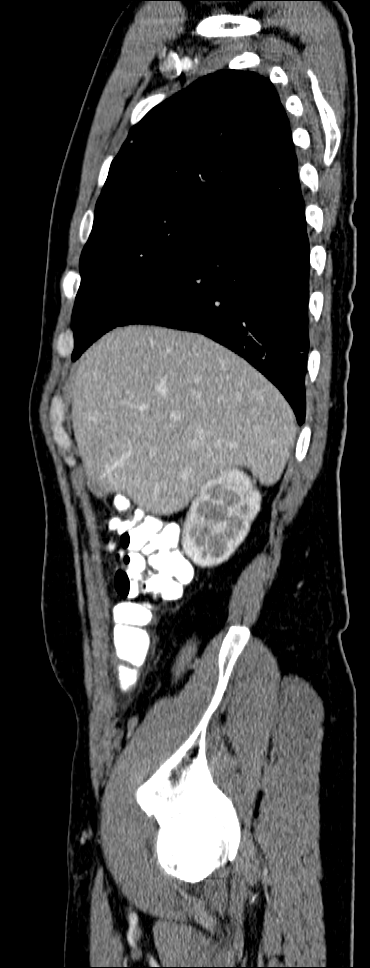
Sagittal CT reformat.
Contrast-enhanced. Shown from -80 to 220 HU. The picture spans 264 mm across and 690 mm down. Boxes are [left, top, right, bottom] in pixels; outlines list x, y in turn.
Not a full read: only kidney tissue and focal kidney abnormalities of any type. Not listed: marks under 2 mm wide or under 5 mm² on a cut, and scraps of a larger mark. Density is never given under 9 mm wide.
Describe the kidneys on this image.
The right renal parenchyma is at [179, 467, 262, 570].
The right kidney shows no marked abnormality here.